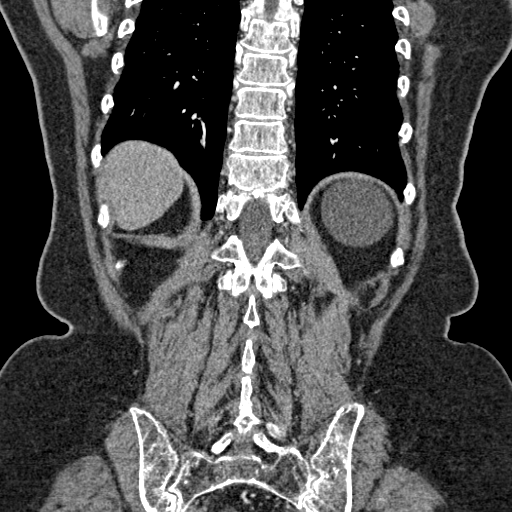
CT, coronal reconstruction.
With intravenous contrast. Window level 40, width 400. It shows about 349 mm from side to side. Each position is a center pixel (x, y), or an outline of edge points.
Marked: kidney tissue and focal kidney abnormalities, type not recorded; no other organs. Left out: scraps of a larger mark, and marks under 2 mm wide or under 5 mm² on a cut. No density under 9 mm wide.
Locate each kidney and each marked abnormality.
The right kidney is not seen on this cut. No left kidney tissue is outlined on this cut, only the focal abnormality.
| Finding | Site and notes | Size | Density | Location |
|---|---|---|---|---|
| focal abnormality, left kidney | - | 50 mm | average density 5 HU, close to water in density | outline (344, 180) (355, 180) (368, 183) (380, 190) (387, 199) (391, 211) (391, 224) (388, 231) (376, 242) (370, 245) (364, 247) (356, 247) (342, 243) (328, 232) (323, 223) (321, 214) (323, 197) (333, 184) |